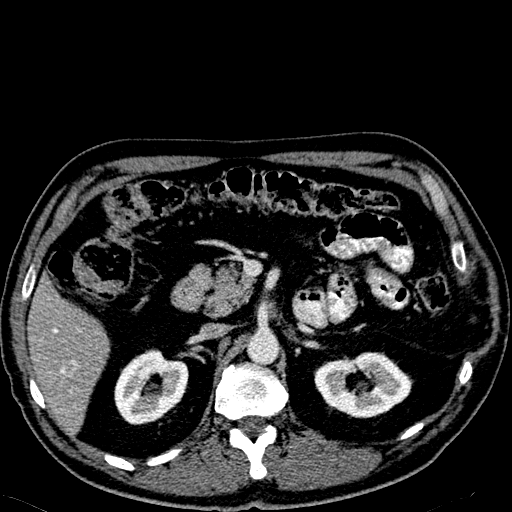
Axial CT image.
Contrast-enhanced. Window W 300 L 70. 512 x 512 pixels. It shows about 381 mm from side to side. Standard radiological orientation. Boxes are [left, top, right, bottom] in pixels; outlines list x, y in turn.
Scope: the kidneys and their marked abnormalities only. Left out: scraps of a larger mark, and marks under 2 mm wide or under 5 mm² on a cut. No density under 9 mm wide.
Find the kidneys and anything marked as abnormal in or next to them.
Right kidney [114, 349, 190, 425]. The left renal parenchyma is at [312, 350, 413, 420].
No focal abnormality is marked in either kidney on this image.